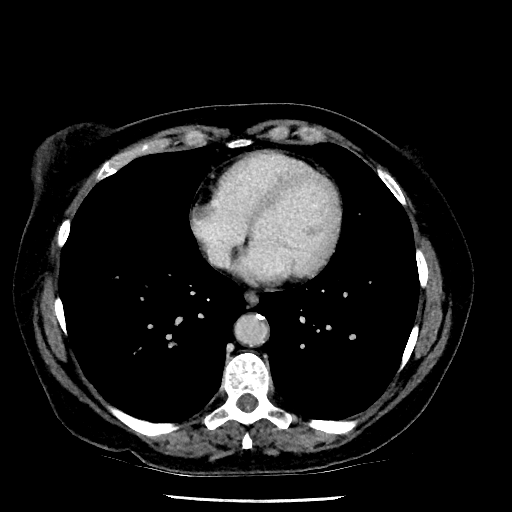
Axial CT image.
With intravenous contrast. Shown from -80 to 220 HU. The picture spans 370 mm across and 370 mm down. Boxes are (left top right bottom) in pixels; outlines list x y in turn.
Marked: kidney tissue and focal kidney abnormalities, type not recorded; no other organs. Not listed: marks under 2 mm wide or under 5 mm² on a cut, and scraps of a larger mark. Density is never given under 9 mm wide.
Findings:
The slice lies above the level of the kidneys, by about 9 cm; no kidney tissue is cut.